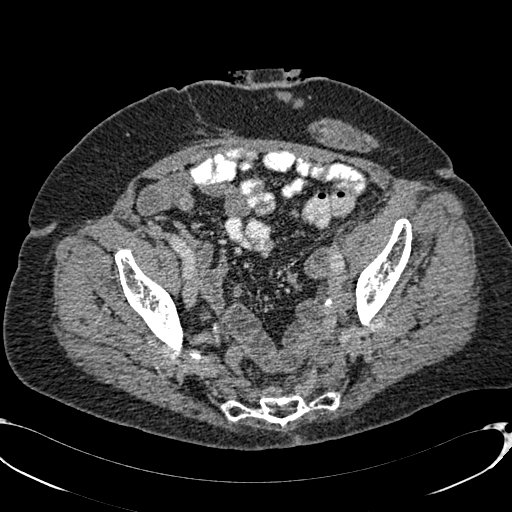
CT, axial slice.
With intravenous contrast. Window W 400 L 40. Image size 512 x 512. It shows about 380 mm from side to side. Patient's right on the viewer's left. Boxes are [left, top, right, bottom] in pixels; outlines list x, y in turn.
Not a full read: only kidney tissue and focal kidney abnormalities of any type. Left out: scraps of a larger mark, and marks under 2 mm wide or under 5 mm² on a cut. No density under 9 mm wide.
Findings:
This slice is about 7 cm below the level of the kidneys and shows no kidney.